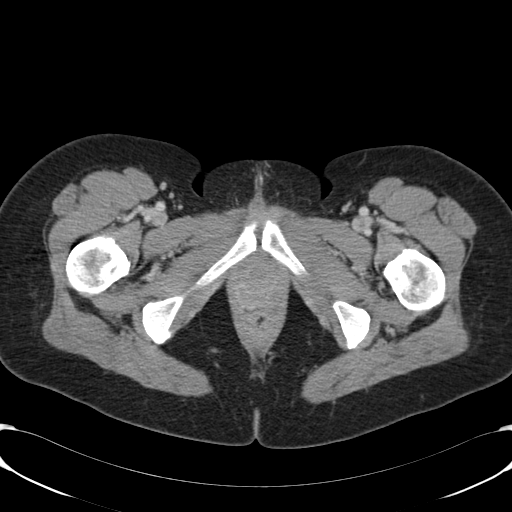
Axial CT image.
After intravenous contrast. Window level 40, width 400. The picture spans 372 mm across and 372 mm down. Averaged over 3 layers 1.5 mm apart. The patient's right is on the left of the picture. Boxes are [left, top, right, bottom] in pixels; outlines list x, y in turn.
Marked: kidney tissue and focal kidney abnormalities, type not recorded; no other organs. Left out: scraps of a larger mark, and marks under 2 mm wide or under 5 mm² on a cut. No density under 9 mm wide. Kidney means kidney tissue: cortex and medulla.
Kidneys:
This slice is about 19 cm below the level of the kidneys and shows no kidney.